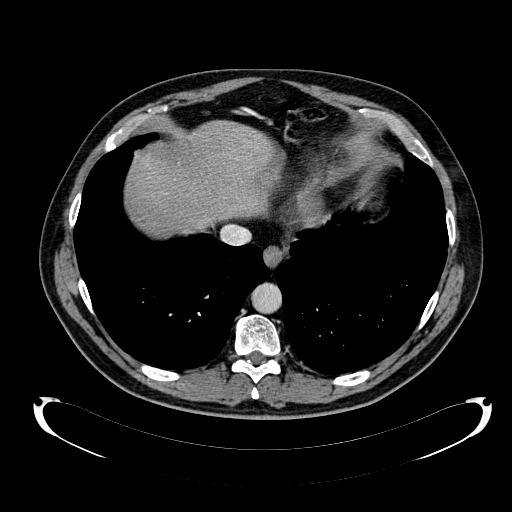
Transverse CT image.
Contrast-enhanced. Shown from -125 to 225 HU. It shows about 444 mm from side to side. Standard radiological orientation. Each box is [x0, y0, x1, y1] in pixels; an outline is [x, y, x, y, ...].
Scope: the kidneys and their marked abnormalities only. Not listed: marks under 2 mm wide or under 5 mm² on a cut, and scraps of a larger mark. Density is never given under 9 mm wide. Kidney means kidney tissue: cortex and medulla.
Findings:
The slice lies above the level of the kidneys, by about 8 cm; no kidney tissue is cut.